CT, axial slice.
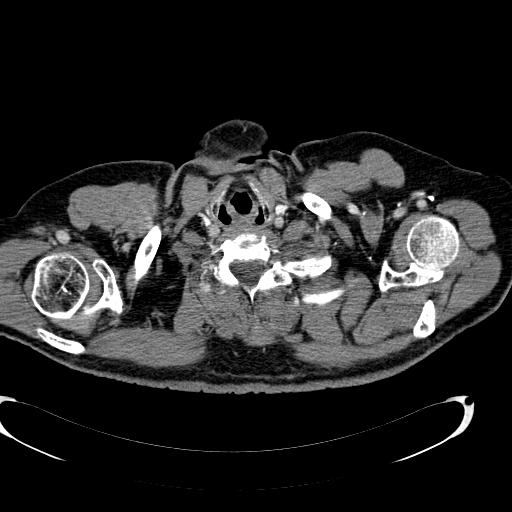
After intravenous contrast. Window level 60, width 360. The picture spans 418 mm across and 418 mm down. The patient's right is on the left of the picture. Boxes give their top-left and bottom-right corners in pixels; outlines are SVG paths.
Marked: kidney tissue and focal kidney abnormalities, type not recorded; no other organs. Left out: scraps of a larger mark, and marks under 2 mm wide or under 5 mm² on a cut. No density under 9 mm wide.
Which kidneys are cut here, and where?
The slice lies above the level of the kidneys, by roughly 28 cm; no kidney tissue is cut.
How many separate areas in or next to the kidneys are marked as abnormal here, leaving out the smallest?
None.